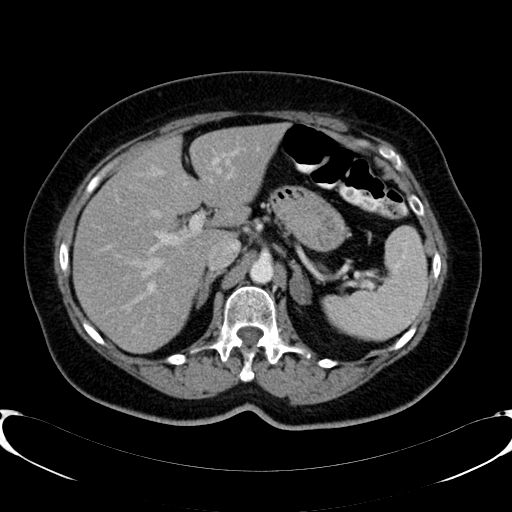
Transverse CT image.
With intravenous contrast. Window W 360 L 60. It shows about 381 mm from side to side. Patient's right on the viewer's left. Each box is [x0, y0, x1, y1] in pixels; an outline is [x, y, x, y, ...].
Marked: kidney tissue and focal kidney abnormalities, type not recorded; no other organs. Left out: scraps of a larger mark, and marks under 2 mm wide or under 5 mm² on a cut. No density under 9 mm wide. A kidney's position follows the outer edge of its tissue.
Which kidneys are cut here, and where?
This slice is less than 3 cm above the level of the kidneys and shows no kidney.
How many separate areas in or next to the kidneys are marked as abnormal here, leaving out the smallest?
None.